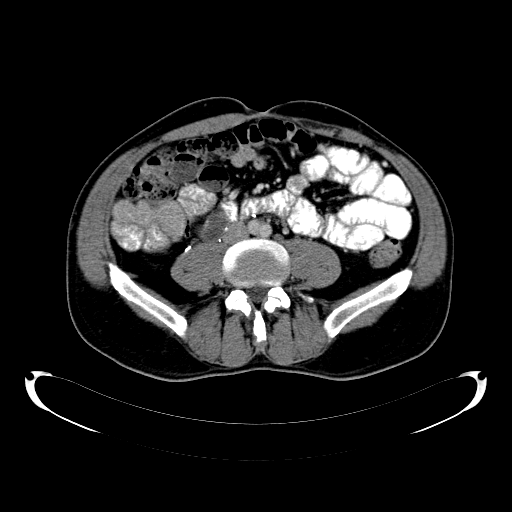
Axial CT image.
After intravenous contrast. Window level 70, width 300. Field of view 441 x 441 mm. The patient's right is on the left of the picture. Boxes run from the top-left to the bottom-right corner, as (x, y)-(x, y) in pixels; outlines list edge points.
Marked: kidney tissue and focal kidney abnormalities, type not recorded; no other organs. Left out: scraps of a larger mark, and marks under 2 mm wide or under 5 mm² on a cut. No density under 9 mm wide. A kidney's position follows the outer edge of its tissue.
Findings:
The slice lies below the level of the kidneys, by less than 3 cm; no kidney tissue is cut.